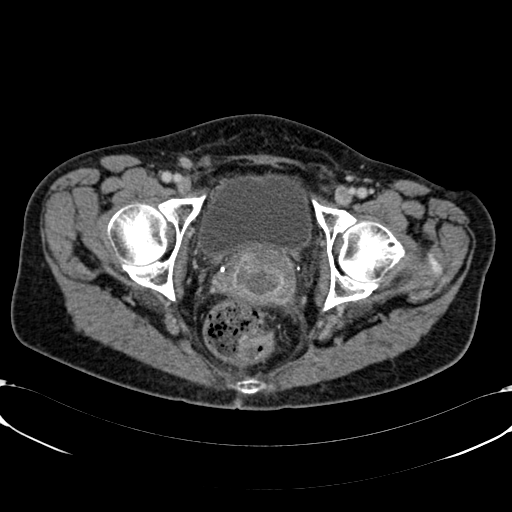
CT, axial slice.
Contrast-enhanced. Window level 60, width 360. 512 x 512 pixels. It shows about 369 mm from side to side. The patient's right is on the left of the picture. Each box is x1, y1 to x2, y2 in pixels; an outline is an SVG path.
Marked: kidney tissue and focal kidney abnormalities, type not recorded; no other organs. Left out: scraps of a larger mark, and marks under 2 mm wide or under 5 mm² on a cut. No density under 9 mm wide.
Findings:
The slice lies below the level of the kidneys, by roughly 16 cm; no kidney tissue is cut.